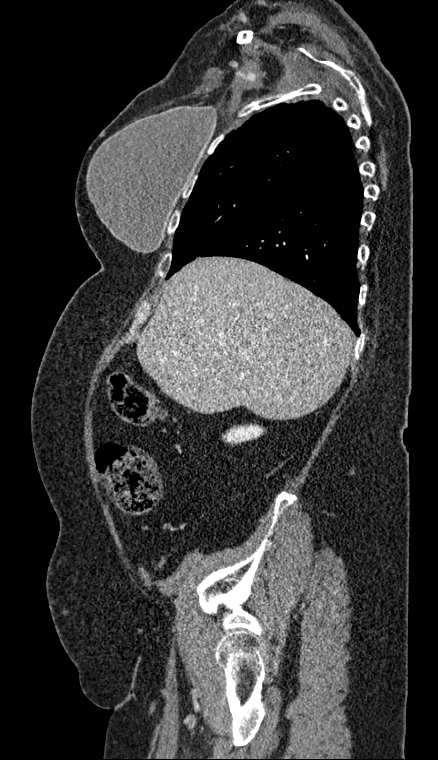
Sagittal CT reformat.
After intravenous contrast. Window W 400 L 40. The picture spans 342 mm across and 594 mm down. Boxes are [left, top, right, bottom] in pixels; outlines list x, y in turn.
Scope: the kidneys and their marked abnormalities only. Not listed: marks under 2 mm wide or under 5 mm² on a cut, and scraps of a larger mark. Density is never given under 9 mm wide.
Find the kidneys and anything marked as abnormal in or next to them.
Right kidney tissue: outline [248, 426, 260, 429, 258, 436, 252, 438, 246, 438, 243, 441, 236, 441, 235, 442, 227, 442, 226, 441, 225, 435, 228, 433, 229, 430, 242, 429].
No focal lesion is recorded in the right kidney on this cut.